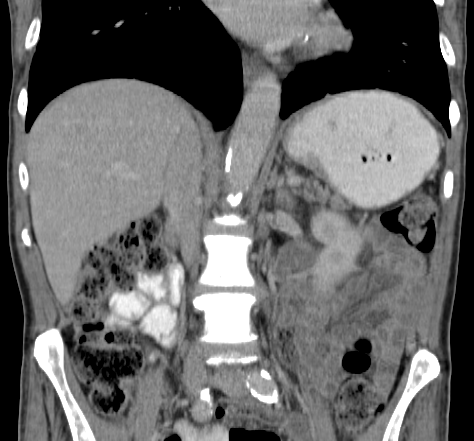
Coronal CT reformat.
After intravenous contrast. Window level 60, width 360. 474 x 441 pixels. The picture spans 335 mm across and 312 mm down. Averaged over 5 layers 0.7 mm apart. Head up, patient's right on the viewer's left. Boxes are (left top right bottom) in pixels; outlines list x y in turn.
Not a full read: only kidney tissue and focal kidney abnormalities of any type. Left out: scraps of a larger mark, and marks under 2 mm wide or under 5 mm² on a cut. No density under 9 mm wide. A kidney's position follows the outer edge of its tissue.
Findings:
The right kidney is not seen on this cut. Left kidney (310 212 366 289).
No focal abnormality is marked in the left kidney on this image.